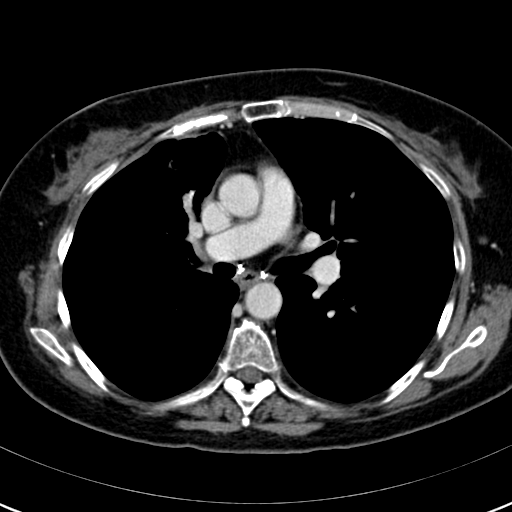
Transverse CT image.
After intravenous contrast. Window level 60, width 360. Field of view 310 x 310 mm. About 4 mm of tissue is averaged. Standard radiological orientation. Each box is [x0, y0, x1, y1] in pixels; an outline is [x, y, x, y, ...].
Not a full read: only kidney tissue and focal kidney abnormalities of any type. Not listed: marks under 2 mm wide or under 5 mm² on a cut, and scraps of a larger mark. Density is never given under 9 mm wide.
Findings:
No kidney is on this slice, which lies roughly 13 cm above the level of the kidneys.